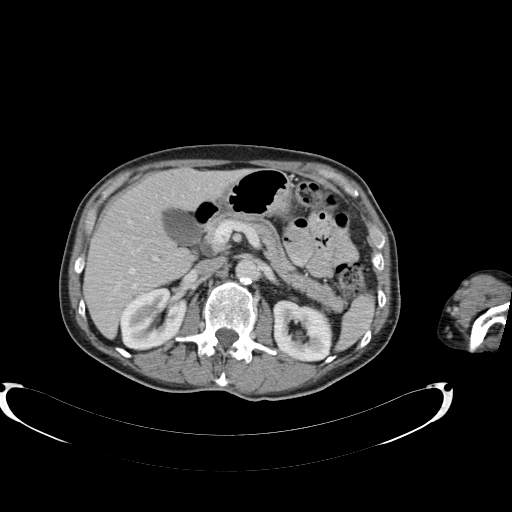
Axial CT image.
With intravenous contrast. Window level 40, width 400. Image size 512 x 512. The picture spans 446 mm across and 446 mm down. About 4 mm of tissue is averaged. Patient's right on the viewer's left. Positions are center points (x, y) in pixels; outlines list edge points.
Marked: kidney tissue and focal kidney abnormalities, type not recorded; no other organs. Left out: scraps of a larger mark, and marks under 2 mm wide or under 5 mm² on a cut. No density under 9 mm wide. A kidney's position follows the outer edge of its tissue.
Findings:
Right kidney tissue: outline (160, 289) (168, 290) (169, 298) (159, 314) (160, 321) (157, 325) (159, 327) (163, 325) (166, 318) (165, 314) (174, 302) (183, 300) (186, 303) (186, 315) (183, 319) (179, 330) (172, 338) (167, 340) (160, 346) (154, 346) (144, 351) (135, 351) (139, 349) (129, 347) (124, 342) (122, 336) (121, 316) (131, 301) (144, 293). Left kidney tissue: outline (282, 300) (296, 303) (300, 307) (314, 307) (325, 315) (331, 329) (331, 345) (329, 353) (323, 360) (315, 362) (300, 361) (283, 353) (278, 348) (274, 337) (274, 306).
No focal abnormality is marked in either kidney on this image.